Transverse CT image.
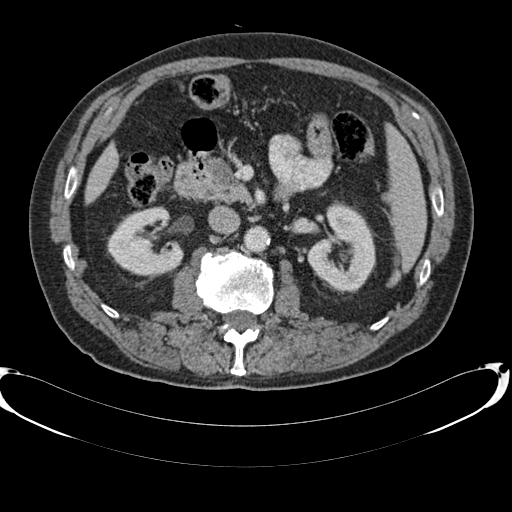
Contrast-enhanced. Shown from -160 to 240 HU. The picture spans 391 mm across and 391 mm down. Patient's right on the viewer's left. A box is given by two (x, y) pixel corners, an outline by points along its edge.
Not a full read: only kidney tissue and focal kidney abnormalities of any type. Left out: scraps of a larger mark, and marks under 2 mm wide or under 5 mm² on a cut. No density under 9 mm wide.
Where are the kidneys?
Right kidney tissue: outline (148, 208) (164, 208) (169, 213) (169, 220) (165, 221) (162, 219) (152, 225) (146, 225) (143, 232) (138, 233) (137, 235) (149, 242) (149, 244) (151, 245) (151, 250) (154, 254) (159, 254) (162, 250) (171, 250) (174, 244) (177, 244) (182, 251) (181, 261) (177, 267) (173, 270) (165, 272) (164, 274) (159, 274) (155, 276) (139, 275) (127, 270) (115, 261) (113, 255) (109, 251) (110, 238) (119, 226) (119, 224) (122, 223) (123, 220) (126, 219) (128, 216) (133, 215) (136, 212) (147, 210); the slice crosses its interpolar region. Left kidney tissue: outline (335, 204) (338, 204) (339, 206) (351, 208) (363, 217) (365, 224) (367, 225) (369, 232) (371, 233) (373, 244) (375, 245) (375, 266) (373, 267) (371, 274) (369, 275) (364, 284) (356, 291) (349, 292) (339, 291) (338, 289) (335, 289) (332, 285) (327, 283) (325, 280) (323, 280) (316, 274) (316, 272) (310, 266) (308, 261) (308, 253) (310, 249) (318, 242) (322, 240) (329, 240) (331, 242) (331, 249) (329, 254) (327, 255) (329, 260) (333, 262) (335, 266) (338, 267) (340, 270) (345, 271) (346, 271) (351, 264) (351, 245) (347, 242) (335, 241) (334, 231) (331, 228) (329, 220) (327, 219) (327, 208) (334, 206).
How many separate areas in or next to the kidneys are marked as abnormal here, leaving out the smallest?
None.
No focal lesion is recorded in either kidney on this cut.